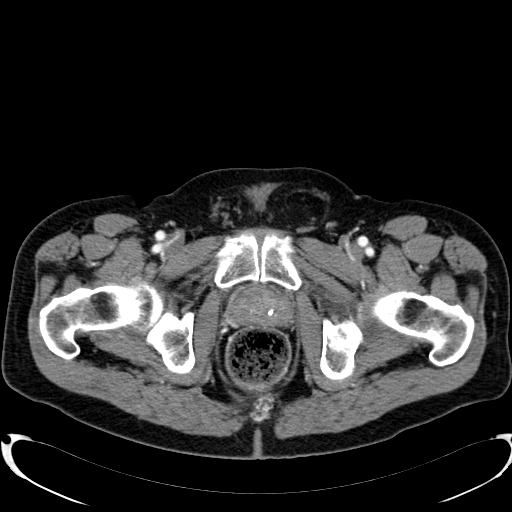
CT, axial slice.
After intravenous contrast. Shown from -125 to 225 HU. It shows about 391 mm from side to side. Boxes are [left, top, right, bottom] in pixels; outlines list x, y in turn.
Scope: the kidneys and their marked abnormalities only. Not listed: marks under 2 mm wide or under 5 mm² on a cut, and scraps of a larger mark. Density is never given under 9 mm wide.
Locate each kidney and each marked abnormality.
No kidney is on this slice, which lies about 18 cm below the level of the kidney.